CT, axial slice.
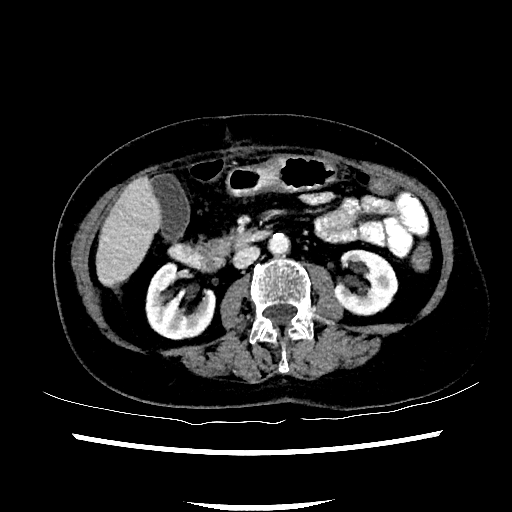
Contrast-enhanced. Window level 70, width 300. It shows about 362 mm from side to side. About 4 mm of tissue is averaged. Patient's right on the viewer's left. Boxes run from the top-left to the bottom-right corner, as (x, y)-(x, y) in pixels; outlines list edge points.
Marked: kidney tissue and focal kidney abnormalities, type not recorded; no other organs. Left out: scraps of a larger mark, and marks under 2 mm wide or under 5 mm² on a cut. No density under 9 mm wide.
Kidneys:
Right kidney tissue: (144, 262)-(217, 340), cut through its middle third. The left renal parenchyma is at (334, 248)-(400, 317).
No focal abnormality is marked in either kidney on this image.